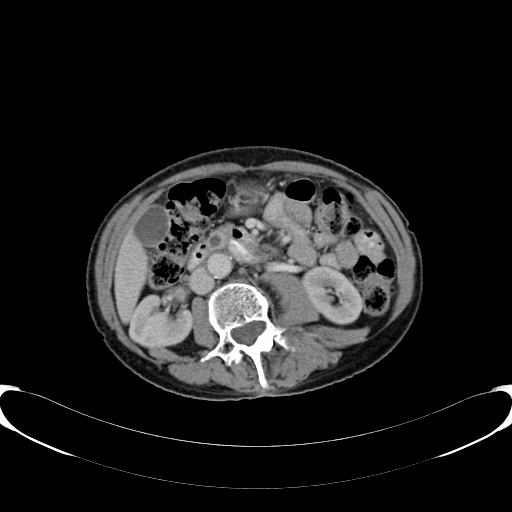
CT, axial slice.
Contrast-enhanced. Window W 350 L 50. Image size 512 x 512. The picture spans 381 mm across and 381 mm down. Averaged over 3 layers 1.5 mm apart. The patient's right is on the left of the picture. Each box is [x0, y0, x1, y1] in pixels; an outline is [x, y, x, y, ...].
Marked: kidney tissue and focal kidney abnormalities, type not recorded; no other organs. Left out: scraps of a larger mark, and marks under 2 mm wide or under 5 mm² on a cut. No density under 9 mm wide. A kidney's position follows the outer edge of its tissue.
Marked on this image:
Right kidney tissue: in two parts, outline [149, 295, 158, 295, 161, 299, 161, 303, 159, 305, 161, 310, 170, 314, 176, 320, 183, 310, 191, 312, 191, 314, 193, 315, 193, 329, 184, 341, 168, 347, 156, 349, 140, 345, 131, 339, 129, 335, 129, 327, 131, 321, 139, 304, 144, 298] and outline [175, 286, 180, 286, 184, 288, 186, 292, 187, 301, 180, 302, 176, 298, 162, 300, 162, 297, 167, 290], at the level of its middle third. Left kidney [300, 264, 365, 327], cut through its lower third.
No focal abnormality is marked in either kidney on this image.